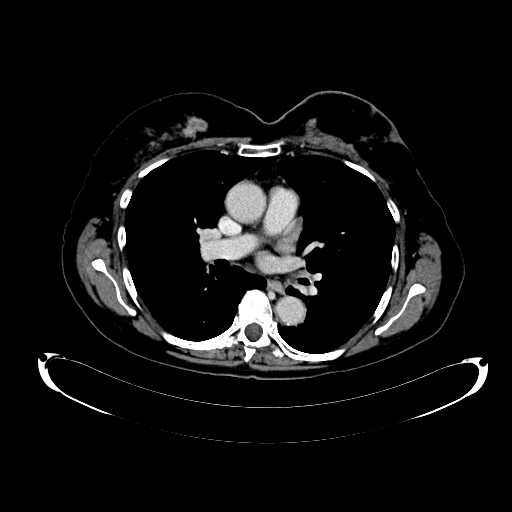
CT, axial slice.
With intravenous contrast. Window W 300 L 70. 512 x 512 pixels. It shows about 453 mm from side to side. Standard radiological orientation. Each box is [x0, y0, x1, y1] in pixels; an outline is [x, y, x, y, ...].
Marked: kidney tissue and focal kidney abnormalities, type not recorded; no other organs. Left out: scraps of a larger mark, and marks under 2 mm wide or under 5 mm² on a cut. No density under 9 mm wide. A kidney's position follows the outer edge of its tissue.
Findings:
No kidney is on this slice, which lies roughly 15 cm above the level of the kidneys.